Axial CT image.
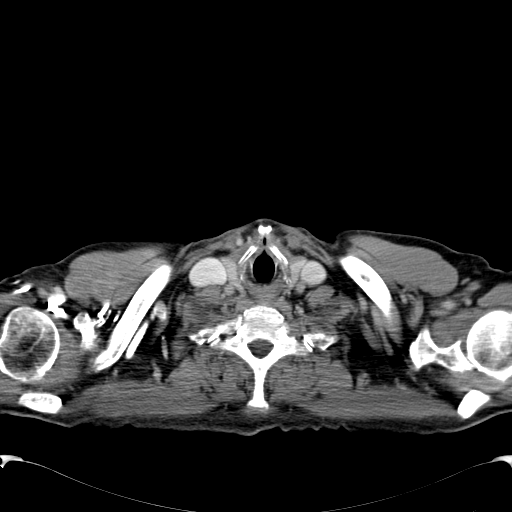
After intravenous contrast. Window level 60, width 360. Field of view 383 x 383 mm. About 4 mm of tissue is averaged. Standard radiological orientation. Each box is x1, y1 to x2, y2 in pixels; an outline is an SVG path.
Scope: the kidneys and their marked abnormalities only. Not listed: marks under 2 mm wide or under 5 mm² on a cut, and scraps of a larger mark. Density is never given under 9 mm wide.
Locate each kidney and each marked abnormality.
This slice is about 26 cm above the level of the kidneys and shows no kidney.